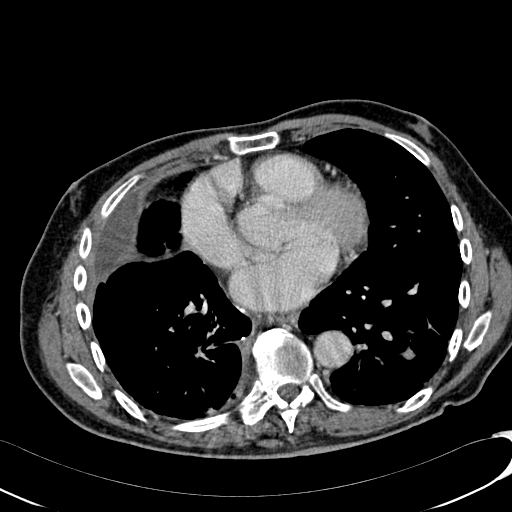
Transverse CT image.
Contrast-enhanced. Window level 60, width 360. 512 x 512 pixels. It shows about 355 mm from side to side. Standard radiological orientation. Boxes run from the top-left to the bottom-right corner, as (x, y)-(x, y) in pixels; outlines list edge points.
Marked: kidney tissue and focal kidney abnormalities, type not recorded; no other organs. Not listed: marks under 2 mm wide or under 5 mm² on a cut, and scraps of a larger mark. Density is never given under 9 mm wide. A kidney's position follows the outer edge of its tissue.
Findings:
The slice lies above the level of the kidneys, by roughly 9 cm; no kidney tissue is cut.